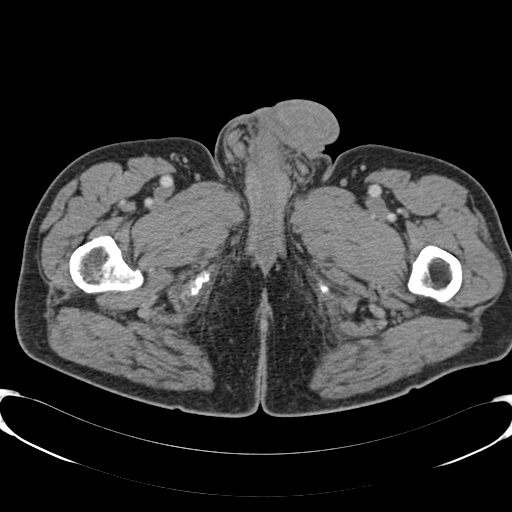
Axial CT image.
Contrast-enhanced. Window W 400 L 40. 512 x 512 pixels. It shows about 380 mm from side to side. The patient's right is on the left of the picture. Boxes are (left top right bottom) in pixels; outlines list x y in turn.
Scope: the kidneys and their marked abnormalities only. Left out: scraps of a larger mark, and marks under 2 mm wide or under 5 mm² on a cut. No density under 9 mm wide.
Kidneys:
This slice is roughly 24 cm below the level of the kidneys and shows no kidney.